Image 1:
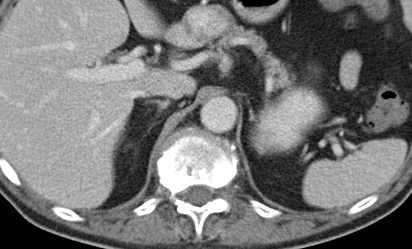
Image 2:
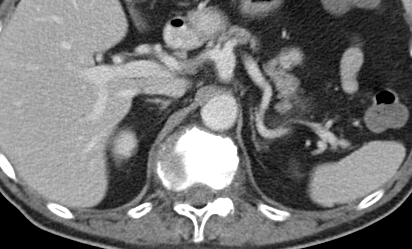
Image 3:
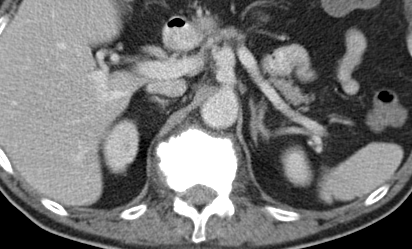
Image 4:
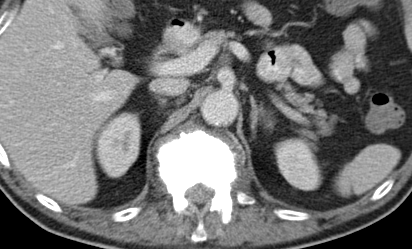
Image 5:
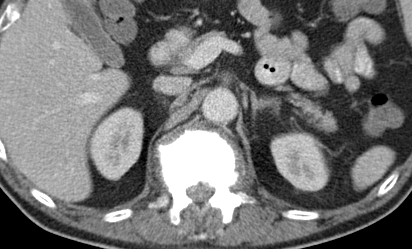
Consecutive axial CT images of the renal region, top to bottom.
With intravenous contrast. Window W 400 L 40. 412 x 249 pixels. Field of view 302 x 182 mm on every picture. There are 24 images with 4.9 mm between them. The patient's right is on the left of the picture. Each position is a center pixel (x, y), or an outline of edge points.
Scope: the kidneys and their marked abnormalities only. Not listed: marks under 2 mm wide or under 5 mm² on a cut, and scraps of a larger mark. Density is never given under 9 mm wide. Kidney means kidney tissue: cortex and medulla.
Right kidney: first seen on image 2. Left kidney: first seen on image 3. On image 5, right kidney center (116, 143) and left kidney center (299, 162). Images 1 to 5: no lesion recorded.
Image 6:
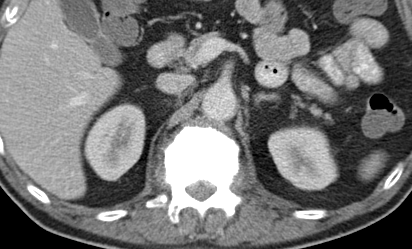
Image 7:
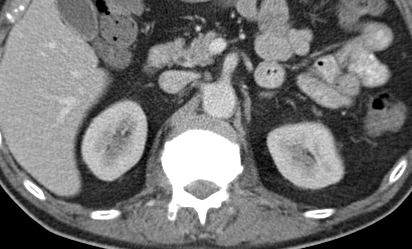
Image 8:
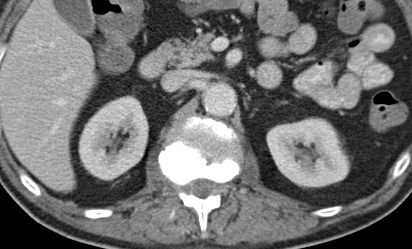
On image 7, right kidney center (115, 141) and left kidney center (305, 156). Images 6 to 8: no lesion recorded.
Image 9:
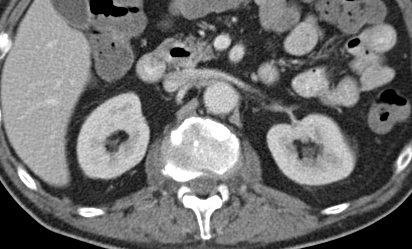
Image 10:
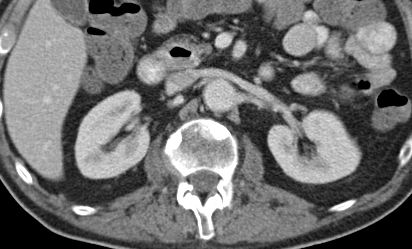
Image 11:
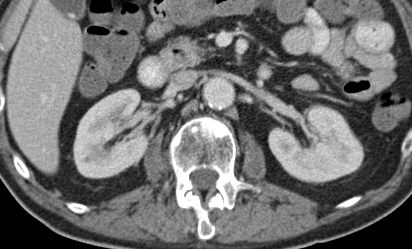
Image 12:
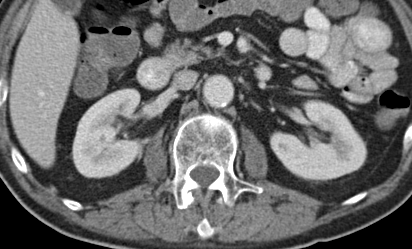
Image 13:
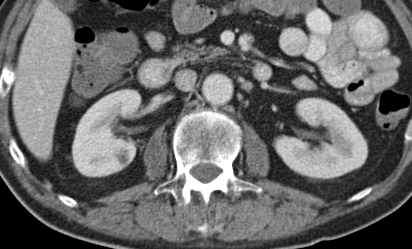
On image 10, right kidney center (113, 134) and left kidney center (313, 147). The right kidney has a lesion of 8 mm, posterolateral part, at the junction of the mid portion and upper pole, seen on image 11, center (87, 159). Another lesion on the right continues beyond image 13.
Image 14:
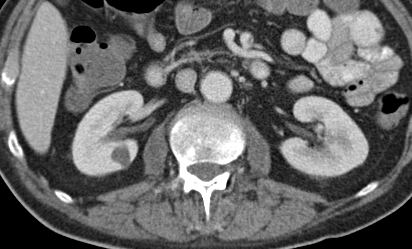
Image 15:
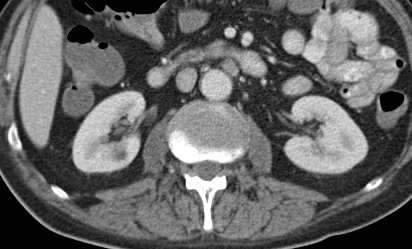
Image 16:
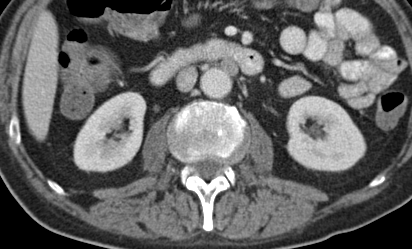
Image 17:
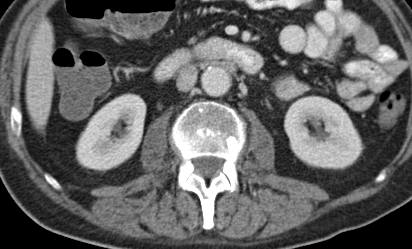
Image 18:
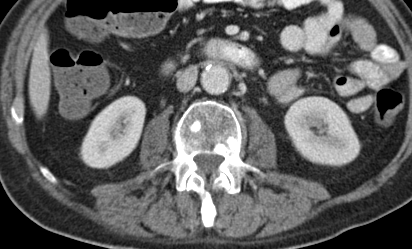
On image 17, right kidney center (111, 132) and left kidney center (323, 132). 17 mm lesion of the right kidney, posteromedial mid portion, on images 13 to 15, widest on image 14 at center (120, 156); about 15 HU inside, near water density, lower than the kidney tissue beside it (about 140 HU).
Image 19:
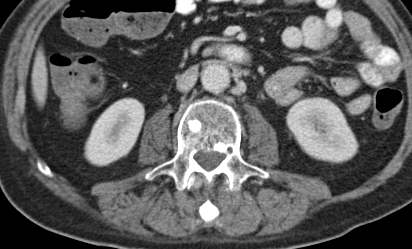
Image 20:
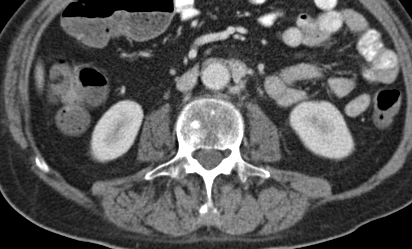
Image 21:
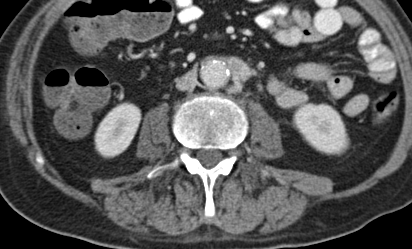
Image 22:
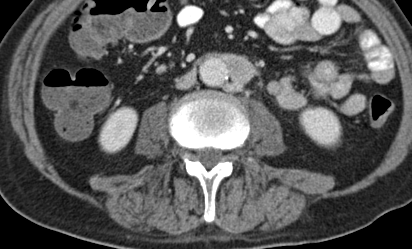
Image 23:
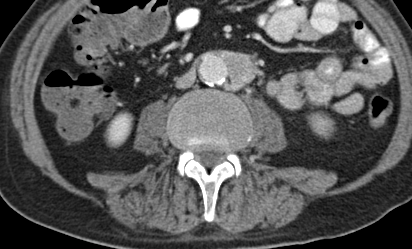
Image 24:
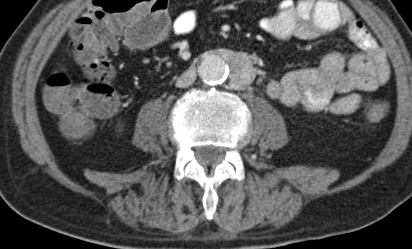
Image 23: right kidney center (120, 129) and left kidney center (321, 124). No lesion is marked on images 19 to 24. The left kidney ends on image 23. Right kidney: last seen on image 23.
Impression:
The right kidney measures about 11 cm from pole to pole (tissue volume about 170 mL), with two marked lesions.
The left kidney measures about 11 cm from pole to pole (tissue volume about 180 mL), with no marked lesions.